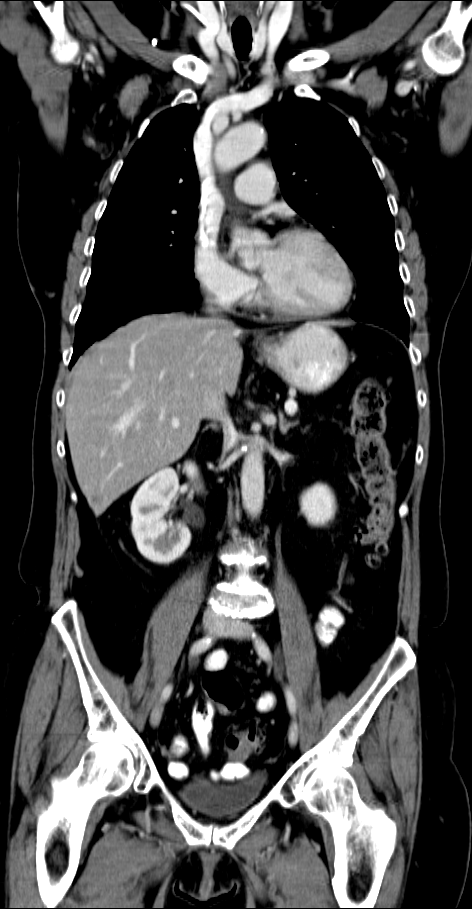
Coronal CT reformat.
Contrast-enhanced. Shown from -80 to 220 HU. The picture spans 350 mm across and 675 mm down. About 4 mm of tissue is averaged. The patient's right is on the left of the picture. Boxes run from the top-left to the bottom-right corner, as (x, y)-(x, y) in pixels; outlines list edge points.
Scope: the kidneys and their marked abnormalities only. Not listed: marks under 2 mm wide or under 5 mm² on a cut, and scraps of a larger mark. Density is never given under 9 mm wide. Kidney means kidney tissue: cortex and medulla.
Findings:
Right kidney tissue: in two parts, outline (169, 466) (175, 469) (179, 489) (177, 493) (174, 493) (172, 495) (167, 511) (164, 517) (161, 519) (163, 523) (169, 529) (178, 524) (188, 527) (191, 540) (183, 554) (169, 563) (161, 564) (153, 562) (143, 555) (138, 549) (136, 540) (132, 533) (131, 502) (143, 483) (149, 477) (164, 467) and (183, 461)-(200, 485). Left kidney (298, 481)-(338, 528).
No focal abnormality is marked in either kidney on this image.